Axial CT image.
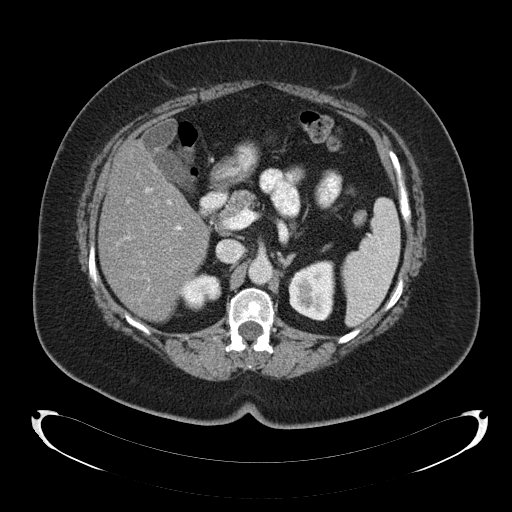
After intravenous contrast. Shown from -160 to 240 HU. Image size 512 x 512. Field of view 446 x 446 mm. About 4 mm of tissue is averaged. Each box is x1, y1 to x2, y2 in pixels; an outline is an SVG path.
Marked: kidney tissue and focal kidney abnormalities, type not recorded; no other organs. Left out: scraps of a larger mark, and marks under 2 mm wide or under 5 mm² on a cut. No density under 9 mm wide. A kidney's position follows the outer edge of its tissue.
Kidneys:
Right kidney x1=182 y1=274 x2=221 y2=309, cut through its upper third. The left renal parenchyma is at x1=287 y1=260 x2=336 y2=323, cut through its upper third.
[{"finding": "abnormality", "kidney": "left", "site": "posteromedial part", "size": "1.1 x 1.0 cm", "density": "attenuation near 70 HU, lower than the kidney tissue beside it (about 155 HU)", "location": "x1=299 y1=295 x2=314 y2=308"}]
No focal abnormality is marked in the right kidney on this image.